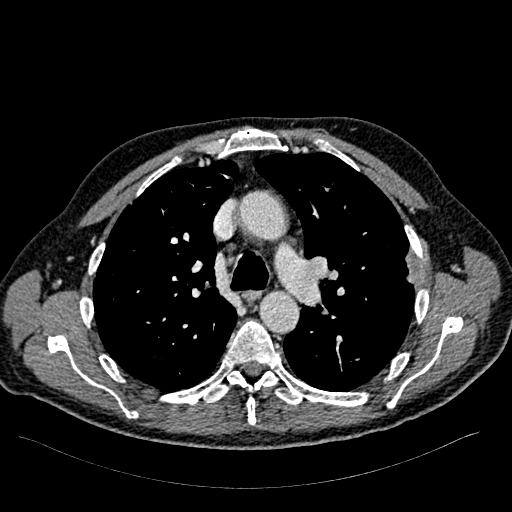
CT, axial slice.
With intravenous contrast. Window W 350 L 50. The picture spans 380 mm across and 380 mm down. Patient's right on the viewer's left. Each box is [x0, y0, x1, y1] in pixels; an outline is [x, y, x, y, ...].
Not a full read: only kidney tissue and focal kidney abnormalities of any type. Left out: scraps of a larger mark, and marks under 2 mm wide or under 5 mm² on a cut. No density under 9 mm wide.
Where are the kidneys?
No kidney is on this slice, which lies roughly 18 cm above the level of the kidneys.
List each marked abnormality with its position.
None.